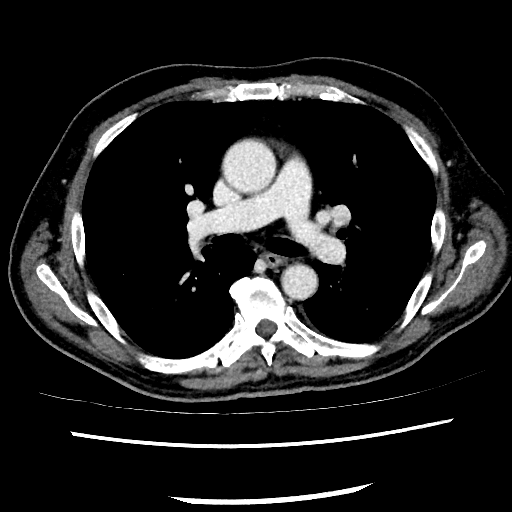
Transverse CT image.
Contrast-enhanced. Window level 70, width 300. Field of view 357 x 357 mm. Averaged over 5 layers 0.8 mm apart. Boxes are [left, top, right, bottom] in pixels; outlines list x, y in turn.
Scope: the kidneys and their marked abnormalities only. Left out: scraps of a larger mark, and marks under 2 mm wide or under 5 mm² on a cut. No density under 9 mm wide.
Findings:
This slice is roughly 14 cm above the level of the kidneys and shows no kidney.